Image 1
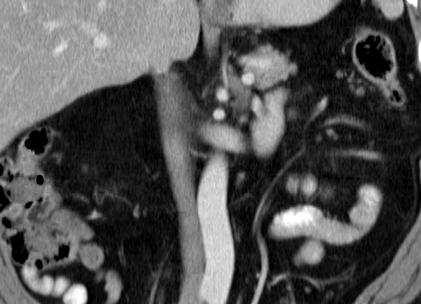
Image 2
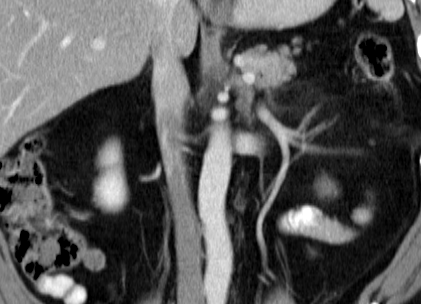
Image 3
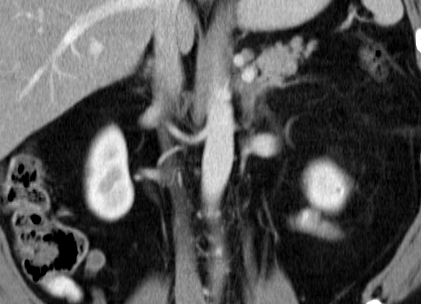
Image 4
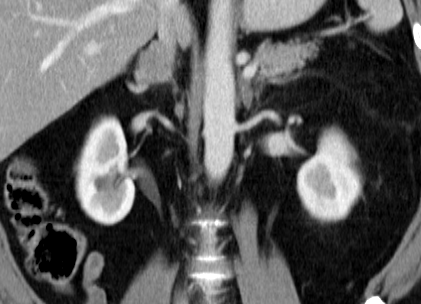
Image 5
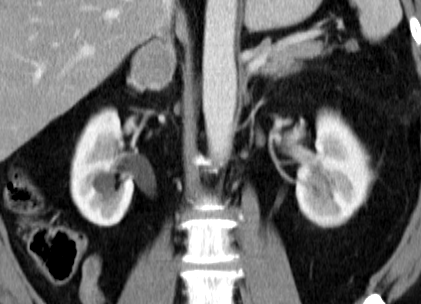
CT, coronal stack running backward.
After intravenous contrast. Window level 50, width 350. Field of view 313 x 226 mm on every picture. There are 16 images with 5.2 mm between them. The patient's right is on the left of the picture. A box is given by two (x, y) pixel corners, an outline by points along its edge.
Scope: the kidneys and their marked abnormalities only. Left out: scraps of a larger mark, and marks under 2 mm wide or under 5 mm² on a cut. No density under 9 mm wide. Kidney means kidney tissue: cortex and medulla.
The right kidney comes into view on image 2. Left kidney: first seen on image 3. Image 4: right kidney (75, 117)-(137, 228) and left kidney (295, 129)-(364, 224). The left kidney has a lesion of 5 x 5 mm, anterior lower pole, seen on image 3, (335, 186)-(343, 194).
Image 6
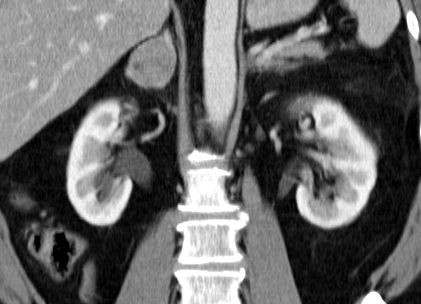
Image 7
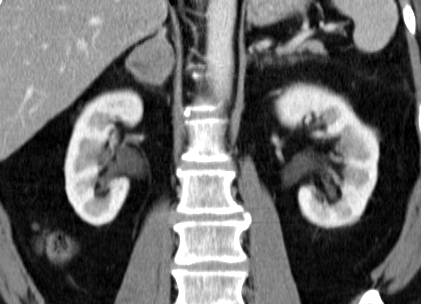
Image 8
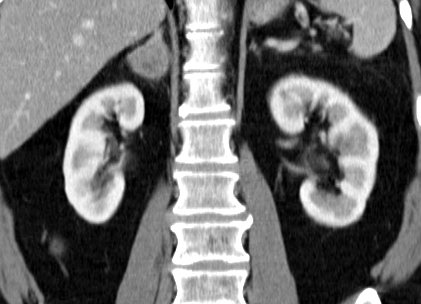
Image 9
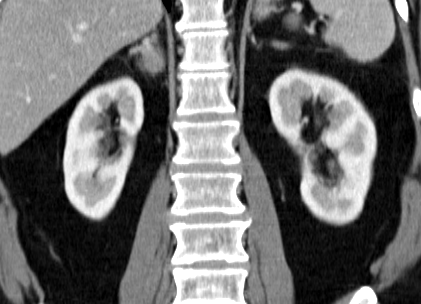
On image 7, right kidney (63, 91)-(144, 228) and left kidney (275, 84)-(381, 232). No lesion is marked on images 6 to 9.
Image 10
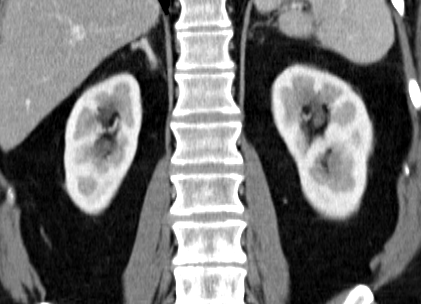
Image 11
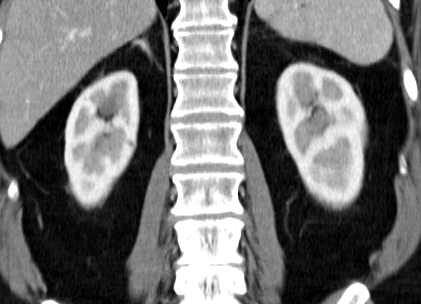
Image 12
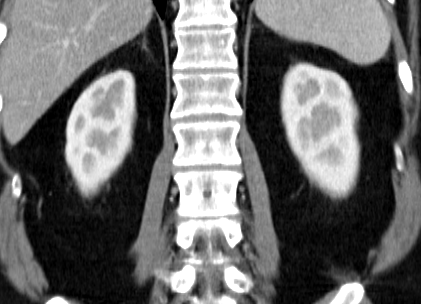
Image 11: right kidney (62, 68)-(141, 208) and left kidney (275, 60)-(368, 210). 6 x 4 mm lesion of the right kidney, medial mid portion, on image 11 at (128, 140)-(136, 148). The left kidney shows a lesion that goes on past image 12.
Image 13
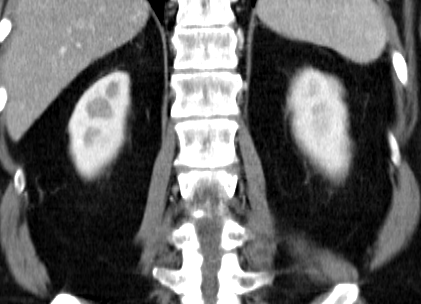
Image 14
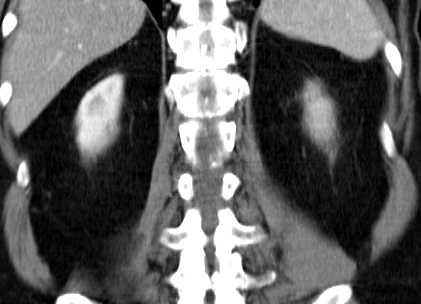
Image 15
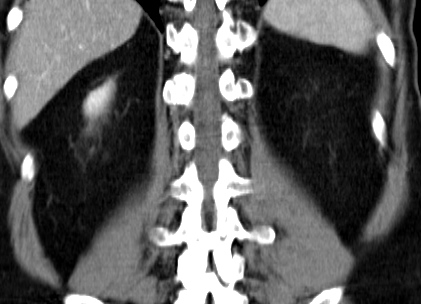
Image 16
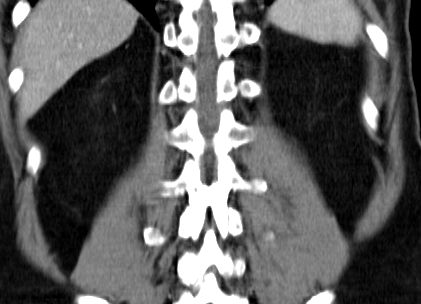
Image 13: right kidney (67, 68)-(131, 180) and left kidney (286, 66)-(353, 179). The left kidney has a lesion of 5 x 4 mm, posterior upper pole, on images 12 to 13, widest on image 12 at (320, 101)-(329, 108). Left kidney: last seen on image 14. Right kidney: last seen on image 15.
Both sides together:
The right kidney measures about 12.5 cm from pole to pole (tissue volume about 190 mL), with one marked lesion seen on these images.
The left kidney measures about 13 cm from pole to pole (tissue volume about 210 mL), with two marked lesions.